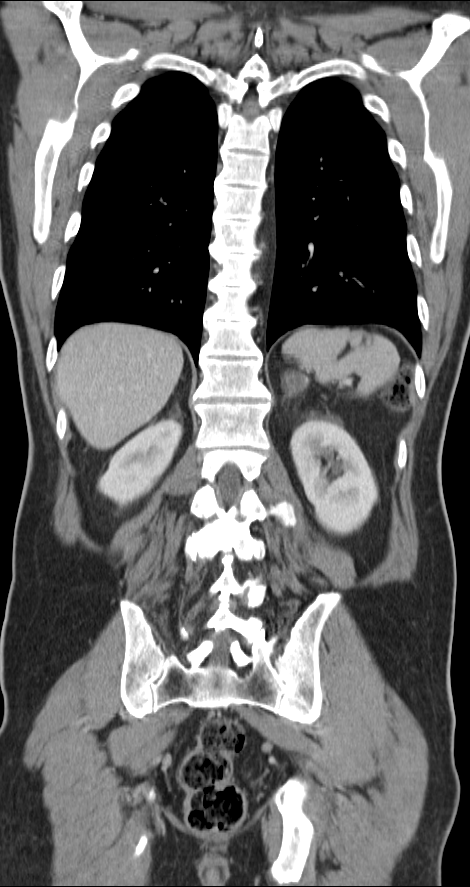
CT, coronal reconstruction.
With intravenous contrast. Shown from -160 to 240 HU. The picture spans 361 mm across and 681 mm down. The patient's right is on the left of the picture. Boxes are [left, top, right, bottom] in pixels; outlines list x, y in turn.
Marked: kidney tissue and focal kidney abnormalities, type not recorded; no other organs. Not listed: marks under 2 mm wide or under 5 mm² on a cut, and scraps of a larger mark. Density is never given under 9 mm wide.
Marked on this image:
Right kidney tissue: outline [171, 419, 175, 420, 180, 424, 181, 433, 179, 442, 173, 452, 172, 458, 166, 469, 162, 475, 155, 481, 149, 491, 128, 503, 119, 503, 106, 495, 99, 487, 100, 479, 107, 471, 111, 459, 116, 454, 116, 452, 123, 447, 129, 440, 131, 440, 134, 436, 144, 431, 146, 428, 153, 424, 157, 424, 164, 420]. Left kidney tissue: outline [309, 420, 321, 420, 332, 424, 336, 424, 348, 432, 361, 449, 373, 475, 374, 482, 377, 487, 377, 499, 365, 522, 351, 532, 341, 534, 333, 530, 328, 530, 325, 526, 322, 525, 317, 517, 313, 505, 306, 495, 300, 477, 298, 475, 293, 460, 291, 441, 296, 429, 301, 424].
No abnormality is recorded in either kidney on this cut.